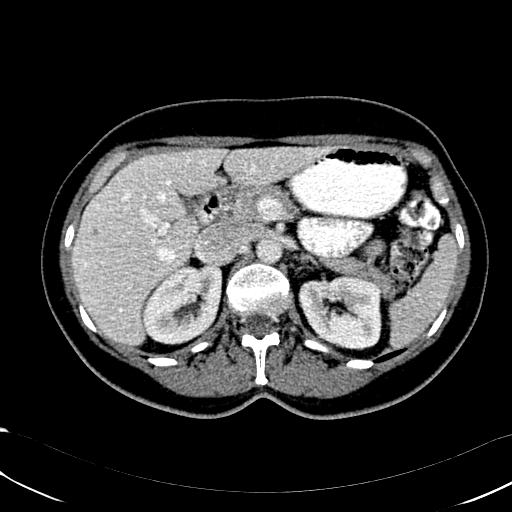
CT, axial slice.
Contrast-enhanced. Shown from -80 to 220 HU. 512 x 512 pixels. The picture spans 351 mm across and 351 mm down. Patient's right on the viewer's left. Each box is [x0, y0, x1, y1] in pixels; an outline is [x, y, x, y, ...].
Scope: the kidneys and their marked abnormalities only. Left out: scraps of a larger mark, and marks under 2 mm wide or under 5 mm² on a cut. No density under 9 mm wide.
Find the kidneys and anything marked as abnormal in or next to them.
Right kidney [141, 265, 224, 346]. Left kidney [297, 275, 383, 351].
No lesion is recorded in either kidney on this cut.